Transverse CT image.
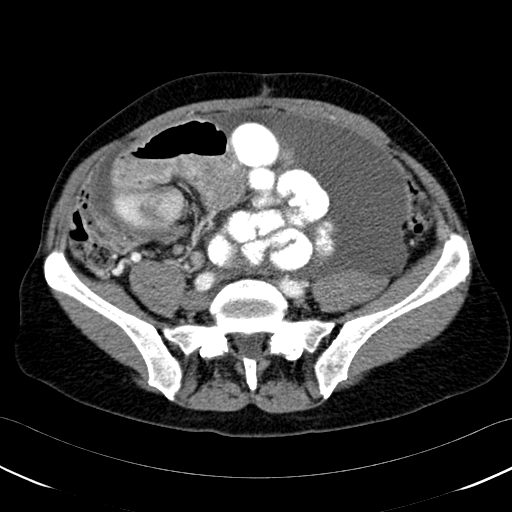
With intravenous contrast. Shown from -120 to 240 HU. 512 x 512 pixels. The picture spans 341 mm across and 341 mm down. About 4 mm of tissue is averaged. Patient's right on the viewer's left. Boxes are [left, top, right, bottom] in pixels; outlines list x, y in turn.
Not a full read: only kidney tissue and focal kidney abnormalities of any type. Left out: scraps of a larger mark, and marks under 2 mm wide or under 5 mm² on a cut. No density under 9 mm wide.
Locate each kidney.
This slice is about 7 cm below the level of the kidneys and shows no kidney.
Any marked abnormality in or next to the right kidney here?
No.
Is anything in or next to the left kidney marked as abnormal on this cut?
No.